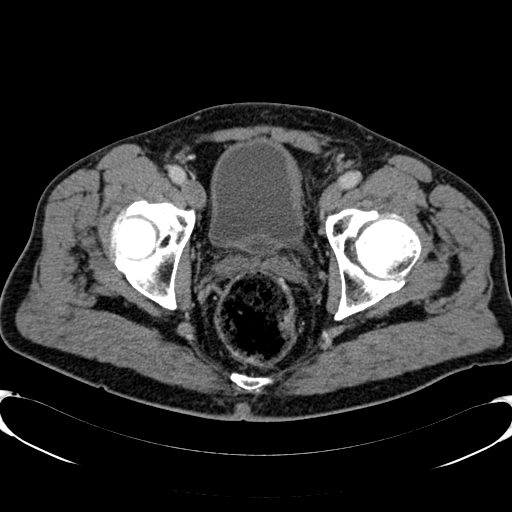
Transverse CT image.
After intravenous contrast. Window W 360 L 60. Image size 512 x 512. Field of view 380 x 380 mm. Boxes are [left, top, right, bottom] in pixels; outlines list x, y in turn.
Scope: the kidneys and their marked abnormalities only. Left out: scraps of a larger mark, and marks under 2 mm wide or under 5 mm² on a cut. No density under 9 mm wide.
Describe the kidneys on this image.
This slice is about 15 cm below the level of the kidneys and shows no kidney.